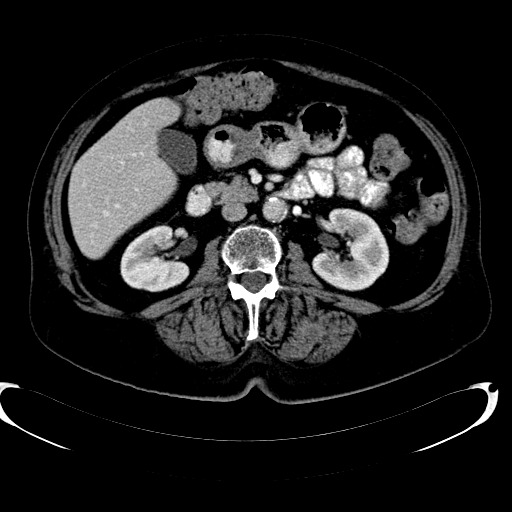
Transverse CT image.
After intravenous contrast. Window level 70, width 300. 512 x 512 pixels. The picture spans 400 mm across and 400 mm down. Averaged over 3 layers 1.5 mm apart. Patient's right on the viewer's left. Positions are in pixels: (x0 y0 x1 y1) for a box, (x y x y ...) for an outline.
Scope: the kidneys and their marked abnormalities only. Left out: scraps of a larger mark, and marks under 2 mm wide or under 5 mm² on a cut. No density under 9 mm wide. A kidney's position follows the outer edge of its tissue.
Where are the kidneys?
Right kidney tissue: (118 223 190 294), cut through its mid portion. Left kidney (310 207 392 293); the slice crosses its mid portion.
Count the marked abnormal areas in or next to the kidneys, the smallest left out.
None to list on this cut.
No focal lesion is recorded in the right kidney on this cut.